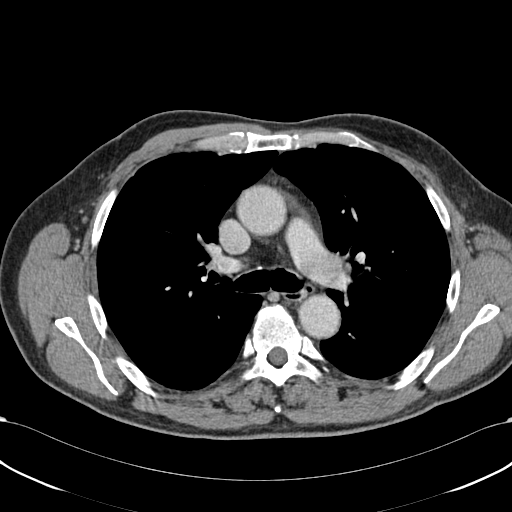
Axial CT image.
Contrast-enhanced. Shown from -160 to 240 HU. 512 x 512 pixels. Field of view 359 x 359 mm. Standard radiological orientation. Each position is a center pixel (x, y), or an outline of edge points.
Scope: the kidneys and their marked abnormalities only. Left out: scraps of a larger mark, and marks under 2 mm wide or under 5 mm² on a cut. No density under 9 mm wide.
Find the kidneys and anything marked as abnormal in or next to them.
No kidney is on this slice, which lies about 18 cm above the level of the kidneys.